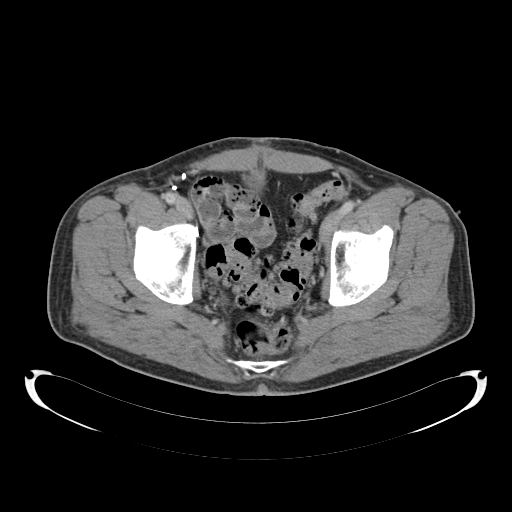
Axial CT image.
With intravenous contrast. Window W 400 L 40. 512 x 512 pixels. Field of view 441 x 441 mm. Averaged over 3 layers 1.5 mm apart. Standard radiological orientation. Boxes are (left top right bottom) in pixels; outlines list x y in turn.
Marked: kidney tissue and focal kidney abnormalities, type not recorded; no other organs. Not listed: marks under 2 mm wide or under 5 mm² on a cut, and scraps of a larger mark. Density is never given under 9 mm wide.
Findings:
This slice is about 12 cm below the level of the kidneys and shows no kidney.